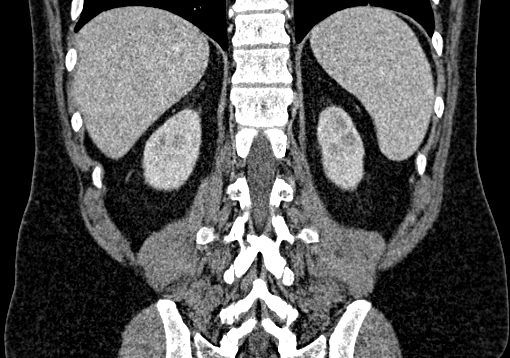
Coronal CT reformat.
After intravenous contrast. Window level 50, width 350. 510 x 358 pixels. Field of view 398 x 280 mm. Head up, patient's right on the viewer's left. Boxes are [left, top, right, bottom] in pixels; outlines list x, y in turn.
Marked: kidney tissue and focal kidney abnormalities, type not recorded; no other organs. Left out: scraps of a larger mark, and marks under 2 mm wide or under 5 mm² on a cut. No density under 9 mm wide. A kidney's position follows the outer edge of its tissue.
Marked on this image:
Right kidney tissue: [142, 107, 202, 190]. The left renal parenchyma is at [316, 105, 366, 190].
No lesion is recorded in either kidney on this cut.